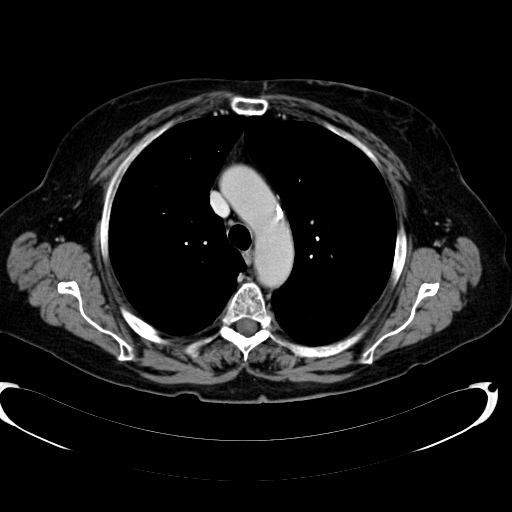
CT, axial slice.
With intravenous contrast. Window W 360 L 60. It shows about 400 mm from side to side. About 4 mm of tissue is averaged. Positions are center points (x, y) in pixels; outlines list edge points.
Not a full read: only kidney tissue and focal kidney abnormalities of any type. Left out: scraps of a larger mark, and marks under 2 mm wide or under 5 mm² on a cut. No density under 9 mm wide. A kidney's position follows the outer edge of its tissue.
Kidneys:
The slice lies above the level of the kidneys, by roughly 22 cm; no kidney tissue is cut.